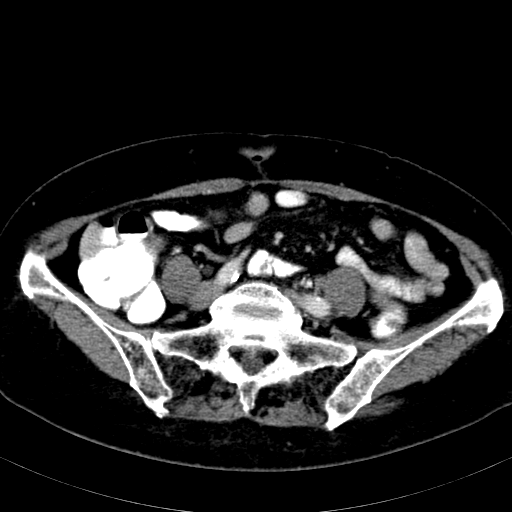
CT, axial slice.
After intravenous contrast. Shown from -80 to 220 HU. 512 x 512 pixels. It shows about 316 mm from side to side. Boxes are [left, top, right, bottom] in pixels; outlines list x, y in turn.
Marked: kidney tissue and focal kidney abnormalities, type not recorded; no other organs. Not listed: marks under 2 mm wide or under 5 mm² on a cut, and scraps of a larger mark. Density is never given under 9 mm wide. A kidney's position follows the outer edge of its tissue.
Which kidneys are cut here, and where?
This slice is about 6 cm below the level of the kidneys and shows no kidney.
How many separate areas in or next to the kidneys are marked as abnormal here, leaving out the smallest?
None.